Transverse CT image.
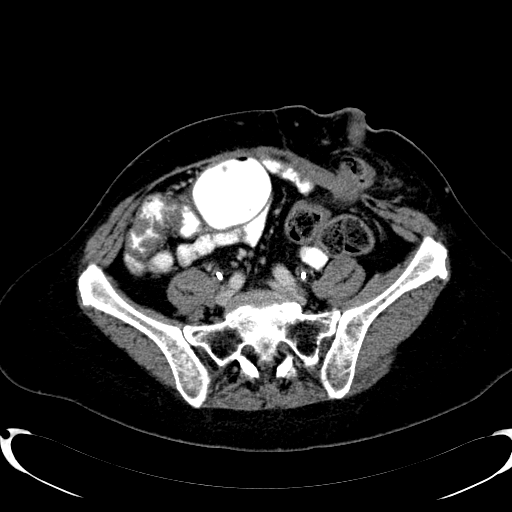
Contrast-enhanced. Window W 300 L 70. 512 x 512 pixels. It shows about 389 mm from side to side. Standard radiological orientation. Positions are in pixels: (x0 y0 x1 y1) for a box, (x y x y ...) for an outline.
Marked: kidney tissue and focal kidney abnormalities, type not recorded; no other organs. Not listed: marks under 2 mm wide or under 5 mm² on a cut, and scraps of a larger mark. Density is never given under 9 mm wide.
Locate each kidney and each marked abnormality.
No kidney is on this slice, which lies roughly 7 cm below the level of the kidneys.